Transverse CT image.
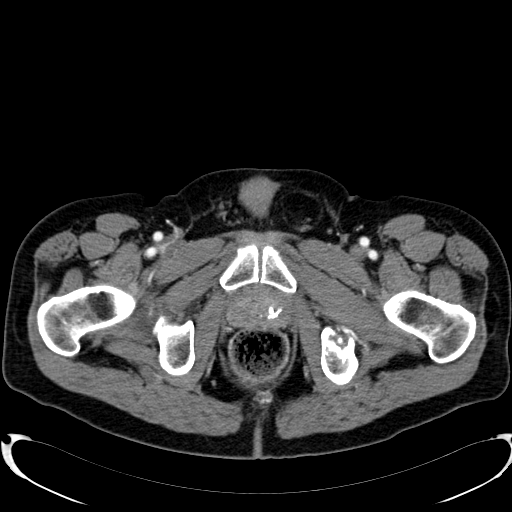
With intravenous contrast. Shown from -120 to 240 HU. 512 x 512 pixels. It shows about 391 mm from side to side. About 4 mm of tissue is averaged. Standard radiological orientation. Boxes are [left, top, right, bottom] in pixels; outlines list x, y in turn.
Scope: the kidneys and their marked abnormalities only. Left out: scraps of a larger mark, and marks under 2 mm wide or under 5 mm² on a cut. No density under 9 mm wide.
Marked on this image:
The slice lies below the level of the kidney, by roughly 19 cm; no kidney tissue is cut.